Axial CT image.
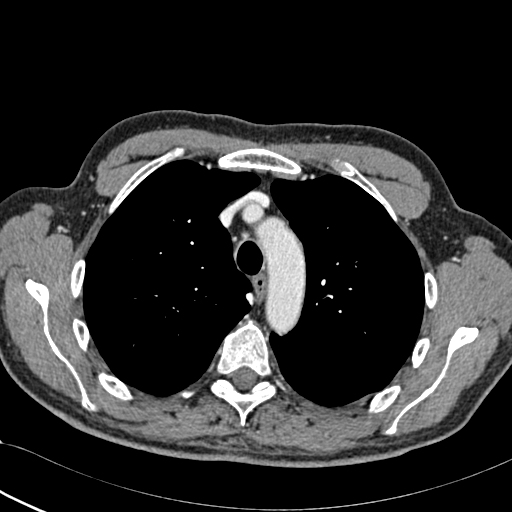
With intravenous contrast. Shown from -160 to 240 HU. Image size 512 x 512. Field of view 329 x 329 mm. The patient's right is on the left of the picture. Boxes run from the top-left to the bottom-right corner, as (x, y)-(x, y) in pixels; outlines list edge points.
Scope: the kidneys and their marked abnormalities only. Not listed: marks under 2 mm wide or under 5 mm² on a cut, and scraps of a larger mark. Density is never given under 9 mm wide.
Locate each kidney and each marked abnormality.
This slice is roughly 20 cm above the level of the kidney and shows no kidney.